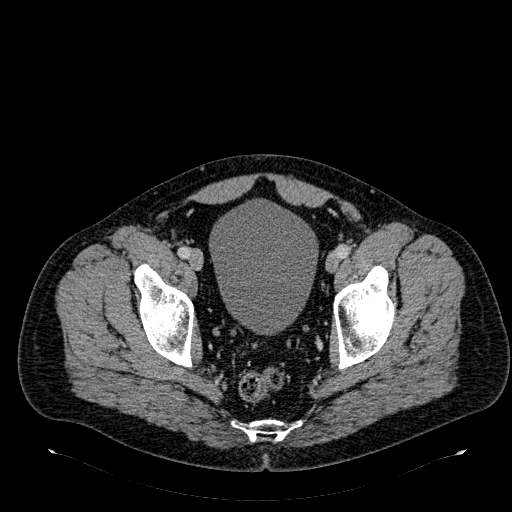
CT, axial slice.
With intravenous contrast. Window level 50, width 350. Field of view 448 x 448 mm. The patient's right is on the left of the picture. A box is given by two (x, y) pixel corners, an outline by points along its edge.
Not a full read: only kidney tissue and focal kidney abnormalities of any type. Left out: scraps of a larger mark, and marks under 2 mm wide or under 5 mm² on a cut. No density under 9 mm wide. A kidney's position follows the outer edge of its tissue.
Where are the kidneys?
No kidney is on this slice, which lies about 18 cm below the level of the kidneys.
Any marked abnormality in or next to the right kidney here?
No.
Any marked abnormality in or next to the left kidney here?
No.